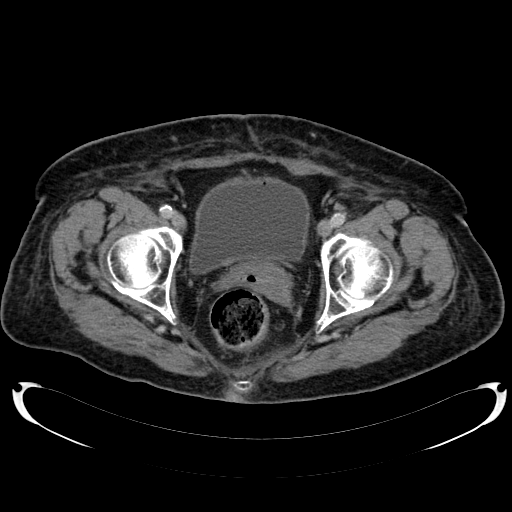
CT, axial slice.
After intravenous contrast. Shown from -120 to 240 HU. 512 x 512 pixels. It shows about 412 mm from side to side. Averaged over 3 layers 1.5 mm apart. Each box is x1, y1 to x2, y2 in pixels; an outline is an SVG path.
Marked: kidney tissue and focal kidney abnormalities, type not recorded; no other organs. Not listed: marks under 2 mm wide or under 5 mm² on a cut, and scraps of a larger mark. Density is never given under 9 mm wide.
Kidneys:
No kidney is on this slice, which lies about 15 cm below the level of the kidneys.